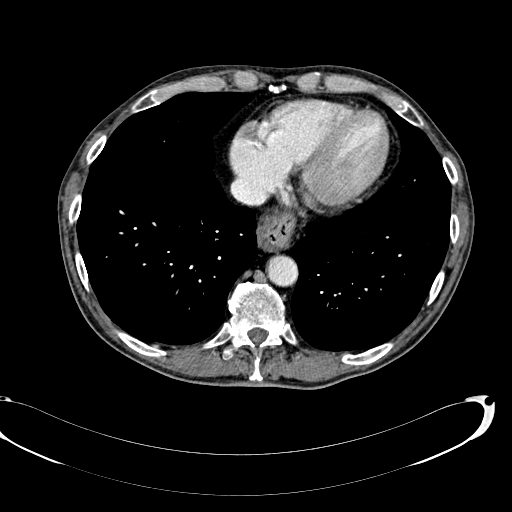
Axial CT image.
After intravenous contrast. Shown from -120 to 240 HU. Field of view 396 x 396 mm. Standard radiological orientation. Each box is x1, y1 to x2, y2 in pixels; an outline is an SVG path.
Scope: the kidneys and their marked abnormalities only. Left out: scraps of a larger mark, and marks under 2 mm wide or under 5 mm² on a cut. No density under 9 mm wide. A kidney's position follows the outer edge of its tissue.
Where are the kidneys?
No kidney is on this slice, which lies roughly 6 cm above the level of the kidney.
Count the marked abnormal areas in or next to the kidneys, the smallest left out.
None.